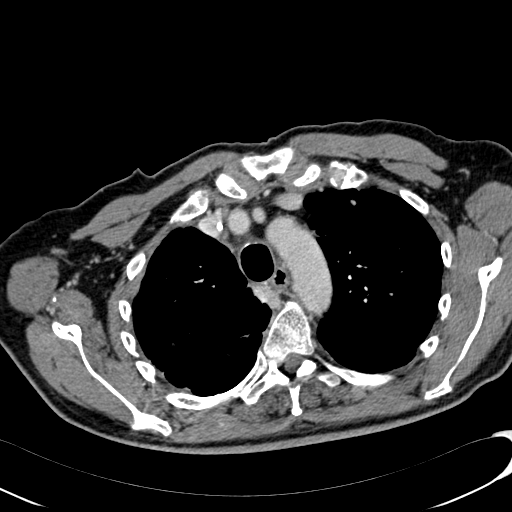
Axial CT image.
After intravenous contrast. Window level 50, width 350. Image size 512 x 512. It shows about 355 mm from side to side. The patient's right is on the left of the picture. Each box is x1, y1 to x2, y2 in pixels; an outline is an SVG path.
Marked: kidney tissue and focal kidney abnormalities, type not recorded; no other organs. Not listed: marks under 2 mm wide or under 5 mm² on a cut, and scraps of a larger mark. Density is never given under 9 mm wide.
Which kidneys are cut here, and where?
No kidney is on this slice, which lies about 20 cm above the level of the kidneys.
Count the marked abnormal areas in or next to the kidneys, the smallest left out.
None.